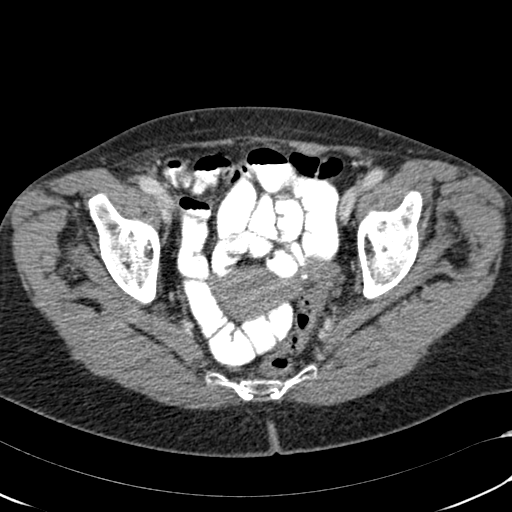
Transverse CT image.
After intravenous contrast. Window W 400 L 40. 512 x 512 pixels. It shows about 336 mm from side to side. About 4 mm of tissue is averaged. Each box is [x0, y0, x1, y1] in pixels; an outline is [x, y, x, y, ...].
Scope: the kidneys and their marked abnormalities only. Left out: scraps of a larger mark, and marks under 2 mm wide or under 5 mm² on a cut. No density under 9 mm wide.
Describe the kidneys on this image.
This slice is about 13 cm below the level of the kidneys and shows no kidney.